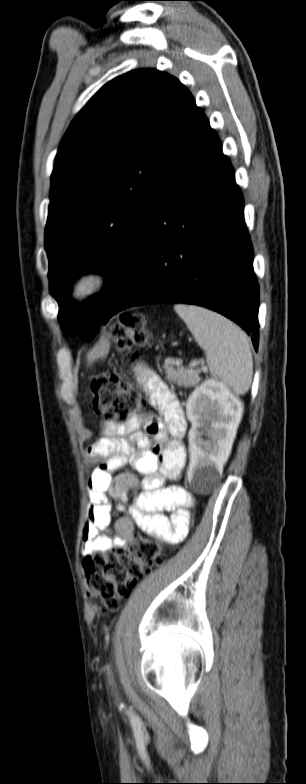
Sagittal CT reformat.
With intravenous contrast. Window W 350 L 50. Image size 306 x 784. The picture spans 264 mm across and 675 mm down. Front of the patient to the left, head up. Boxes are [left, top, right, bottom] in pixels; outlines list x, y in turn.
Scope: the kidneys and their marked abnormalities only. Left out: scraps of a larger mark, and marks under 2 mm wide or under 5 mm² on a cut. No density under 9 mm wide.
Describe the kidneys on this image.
Left kidney tissue: outline [206, 379, 219, 380, 221, 383, 225, 385, 225, 387, 230, 392, 239, 397, 244, 406, 244, 413, 241, 418, 241, 422, 233, 442, 231, 454, 227, 460, 222, 475, 214, 467, 203, 467, 196, 472, 192, 476, 192, 479, 189, 480, 189, 431, 191, 424, 187, 416, 185, 402, 188, 399, 191, 392].
| Finding and side | Description | Size on this cut | Attenuation | Position |
|---|---|---|---|---|
| focal lesion, left kidney | lower third | 29 mm | about 10 HU inside, near water density | [189, 466, 223, 497] |